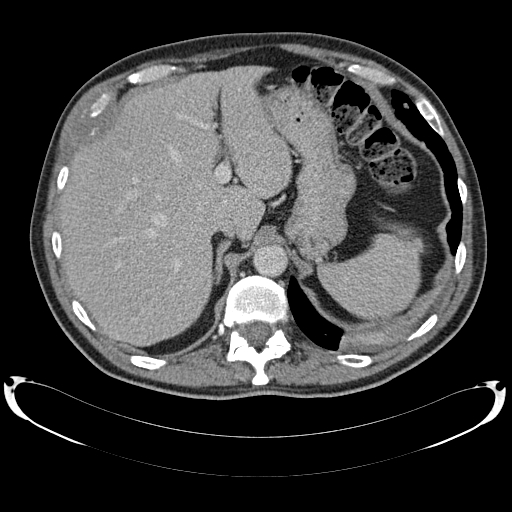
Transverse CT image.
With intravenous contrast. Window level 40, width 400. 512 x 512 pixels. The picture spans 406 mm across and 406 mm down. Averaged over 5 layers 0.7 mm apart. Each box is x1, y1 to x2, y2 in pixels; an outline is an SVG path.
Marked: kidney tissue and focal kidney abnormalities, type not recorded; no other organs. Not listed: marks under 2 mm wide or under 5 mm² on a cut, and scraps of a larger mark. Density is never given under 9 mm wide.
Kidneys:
The slice lies above the level of the kidneys, by less than 3 cm; no kidney tissue is cut.